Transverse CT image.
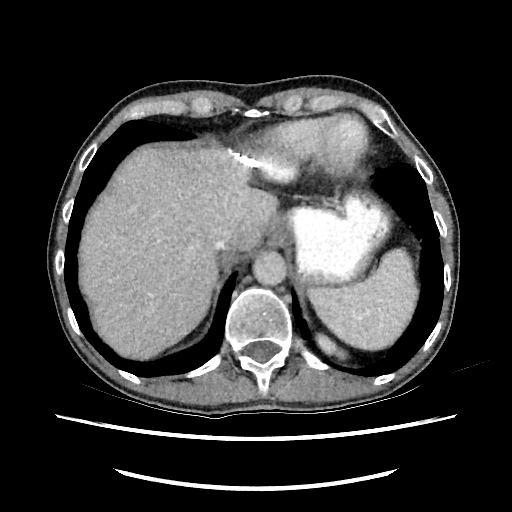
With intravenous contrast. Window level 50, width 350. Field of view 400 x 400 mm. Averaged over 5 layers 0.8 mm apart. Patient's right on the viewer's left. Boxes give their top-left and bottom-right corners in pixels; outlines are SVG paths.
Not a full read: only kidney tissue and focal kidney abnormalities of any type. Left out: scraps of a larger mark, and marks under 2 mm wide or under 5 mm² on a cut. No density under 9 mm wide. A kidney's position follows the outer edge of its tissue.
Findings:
No right kidney on this image. Left kidney tissue: x1=315 y1=333 x2=350 y2=362, at the level of its upper third.
The left kidney shows no marked abnormality here.